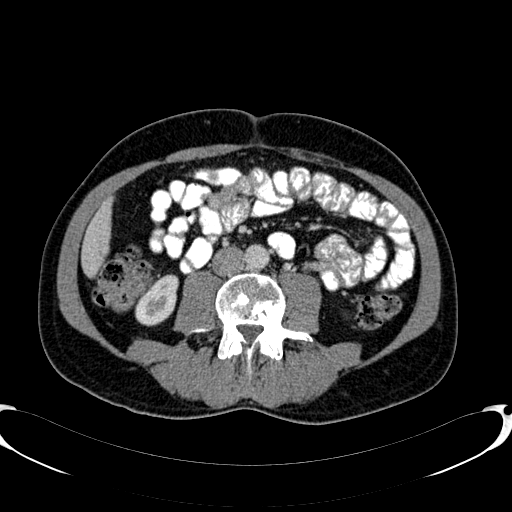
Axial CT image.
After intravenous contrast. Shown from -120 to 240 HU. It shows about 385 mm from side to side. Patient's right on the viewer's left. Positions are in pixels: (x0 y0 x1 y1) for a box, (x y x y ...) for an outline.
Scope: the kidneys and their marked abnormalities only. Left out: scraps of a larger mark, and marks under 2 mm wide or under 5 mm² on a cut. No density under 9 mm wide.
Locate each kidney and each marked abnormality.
The right renal parenchyma is at (134 273 181 329); the slice crosses its lower third. This cut lies at the very end of the left kidney.
The right kidney shows no marked focal lesion here.